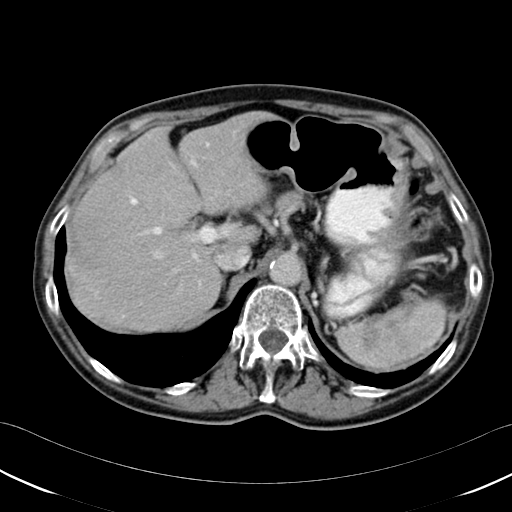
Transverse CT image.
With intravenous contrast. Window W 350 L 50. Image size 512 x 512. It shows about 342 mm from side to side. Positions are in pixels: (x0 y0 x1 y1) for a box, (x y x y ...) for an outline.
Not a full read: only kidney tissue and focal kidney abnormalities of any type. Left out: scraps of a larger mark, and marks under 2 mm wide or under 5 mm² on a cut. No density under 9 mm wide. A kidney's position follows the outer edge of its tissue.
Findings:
No kidney is on this slice, which lies less than 3 cm above the level of the kidneys.